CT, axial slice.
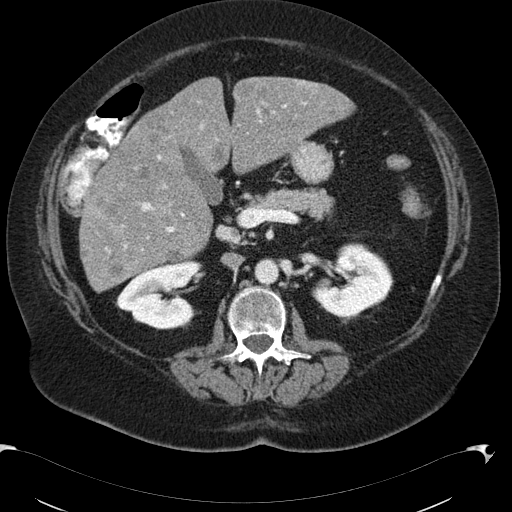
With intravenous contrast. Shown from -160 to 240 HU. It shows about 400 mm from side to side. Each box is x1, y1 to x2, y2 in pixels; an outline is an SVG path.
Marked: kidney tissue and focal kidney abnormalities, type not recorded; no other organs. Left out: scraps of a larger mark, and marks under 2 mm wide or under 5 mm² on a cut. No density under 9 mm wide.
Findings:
Right kidney tissue: x1=116 y1=262 x2=202 y2=331; the slice crosses its interpolar region. Left kidney x1=313 y1=242 x2=394 y2=319, at the level of its interpolar region.
No lesion is recorded in the right kidney on this cut.